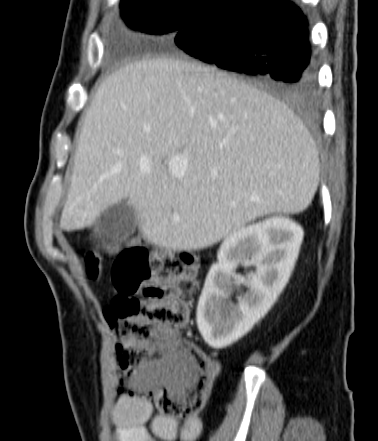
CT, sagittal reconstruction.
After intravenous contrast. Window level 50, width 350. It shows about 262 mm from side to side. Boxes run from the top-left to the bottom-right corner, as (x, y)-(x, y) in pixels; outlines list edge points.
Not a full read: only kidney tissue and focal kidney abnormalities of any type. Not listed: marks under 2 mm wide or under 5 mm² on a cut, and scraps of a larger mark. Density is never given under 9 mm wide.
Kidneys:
The right renal parenchyma is at (195, 215)-(306, 350).
No focal abnormality is marked in the right kidney on this image.